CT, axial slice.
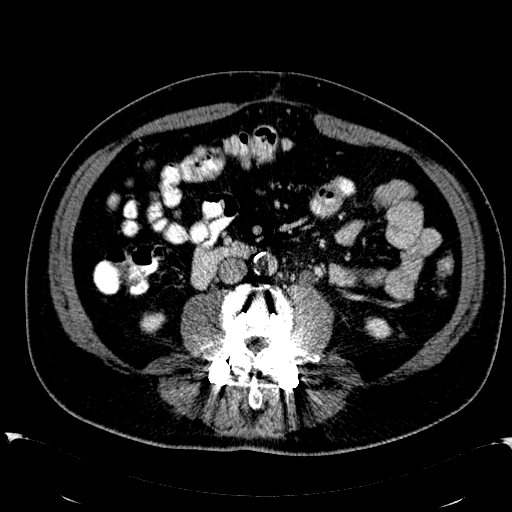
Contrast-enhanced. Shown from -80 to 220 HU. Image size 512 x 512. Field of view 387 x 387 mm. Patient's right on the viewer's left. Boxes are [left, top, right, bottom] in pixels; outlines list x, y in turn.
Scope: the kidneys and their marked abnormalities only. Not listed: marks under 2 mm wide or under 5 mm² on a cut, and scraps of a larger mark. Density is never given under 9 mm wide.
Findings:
Right kidney tissue: outline [155, 314, 162, 314, 164, 317, 164, 321, 159, 329, 152, 332, 148, 332, 142, 328, 141, 322, 143, 319], cut through its lower pole. Left kidney tissue: outline [369, 318, 380, 318, 385, 320, 388, 323, 390, 328, 392, 329, 392, 333, 386, 339, 376, 339, 375, 337, 369, 335, 366, 332, 365, 329, 366, 320], at the level of its lower pole.
No focal abnormality is marked in either kidney on this image.